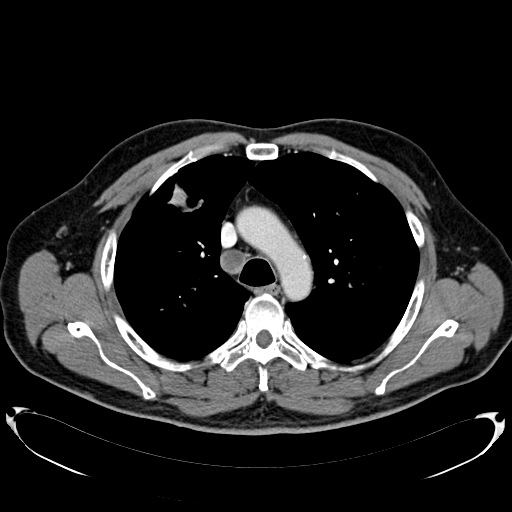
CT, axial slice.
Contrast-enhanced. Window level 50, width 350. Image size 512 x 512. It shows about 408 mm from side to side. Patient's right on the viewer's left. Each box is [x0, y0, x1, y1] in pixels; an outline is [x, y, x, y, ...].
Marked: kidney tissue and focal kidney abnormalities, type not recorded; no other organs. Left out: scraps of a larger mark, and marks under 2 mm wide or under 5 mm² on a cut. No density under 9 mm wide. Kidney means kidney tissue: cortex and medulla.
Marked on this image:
No kidney is on this slice, which lies roughly 22 cm above the level of the kidneys.